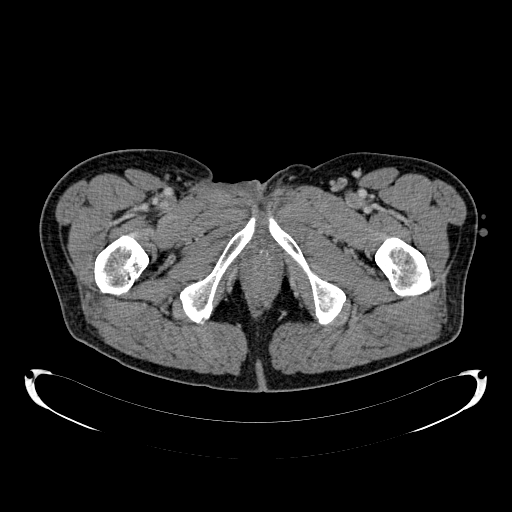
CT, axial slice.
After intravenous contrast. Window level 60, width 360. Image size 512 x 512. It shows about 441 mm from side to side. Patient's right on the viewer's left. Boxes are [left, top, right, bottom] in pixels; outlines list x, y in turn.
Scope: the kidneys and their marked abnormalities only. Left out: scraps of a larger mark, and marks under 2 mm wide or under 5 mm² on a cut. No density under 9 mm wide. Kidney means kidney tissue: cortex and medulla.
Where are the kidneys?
No kidney is on this slice, which lies roughly 20 cm below the level of the kidneys.
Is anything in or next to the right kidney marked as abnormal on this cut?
No.
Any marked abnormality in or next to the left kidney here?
No.